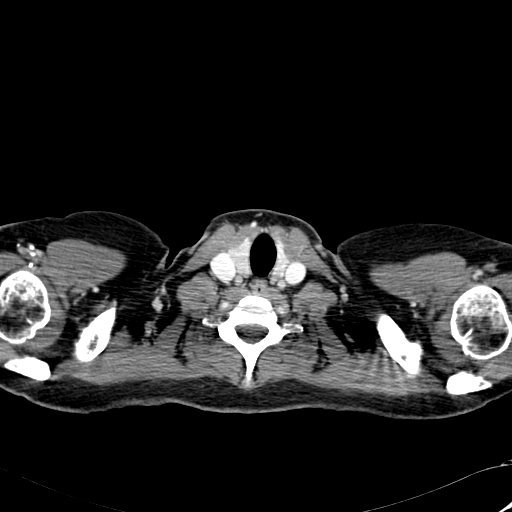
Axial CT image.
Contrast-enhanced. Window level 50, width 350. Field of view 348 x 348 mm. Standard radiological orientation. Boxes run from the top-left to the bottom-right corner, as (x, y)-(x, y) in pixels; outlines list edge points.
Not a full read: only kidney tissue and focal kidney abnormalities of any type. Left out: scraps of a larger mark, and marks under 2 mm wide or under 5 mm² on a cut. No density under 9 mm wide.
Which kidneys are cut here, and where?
The slice lies above the level of the kidneys, by about 27 cm; no kidney tissue is cut.
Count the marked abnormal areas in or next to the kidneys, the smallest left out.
None.